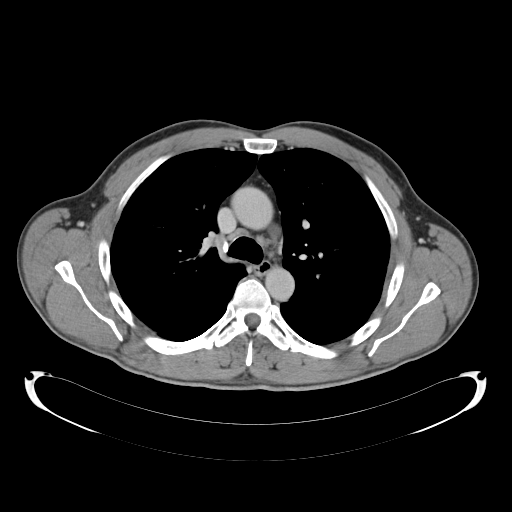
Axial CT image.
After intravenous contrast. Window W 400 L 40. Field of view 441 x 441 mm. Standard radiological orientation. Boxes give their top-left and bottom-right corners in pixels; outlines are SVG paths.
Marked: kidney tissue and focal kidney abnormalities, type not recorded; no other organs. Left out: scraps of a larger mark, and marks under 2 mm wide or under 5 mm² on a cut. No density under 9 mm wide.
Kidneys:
No kidney is on this slice, which lies roughly 20 cm above the level of the kidneys.